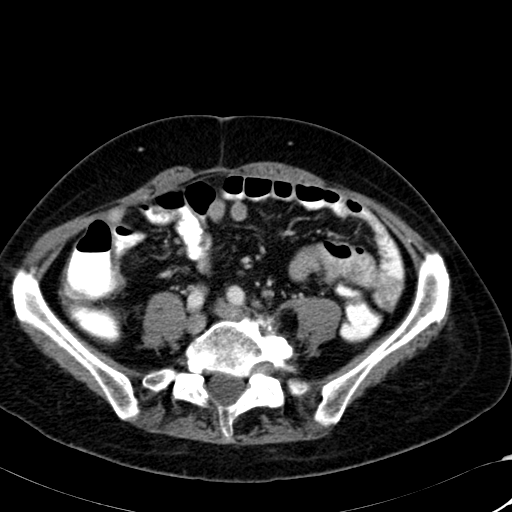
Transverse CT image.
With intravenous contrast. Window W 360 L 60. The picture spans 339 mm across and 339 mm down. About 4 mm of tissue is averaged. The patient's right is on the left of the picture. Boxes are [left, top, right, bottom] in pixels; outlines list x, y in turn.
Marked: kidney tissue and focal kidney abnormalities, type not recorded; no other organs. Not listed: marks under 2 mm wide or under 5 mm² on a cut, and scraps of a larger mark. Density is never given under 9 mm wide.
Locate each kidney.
The slice lies below the level of the kidney, by about 5 cm; no kidney tissue is cut.
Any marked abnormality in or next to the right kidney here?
No.
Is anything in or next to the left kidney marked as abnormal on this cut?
No.